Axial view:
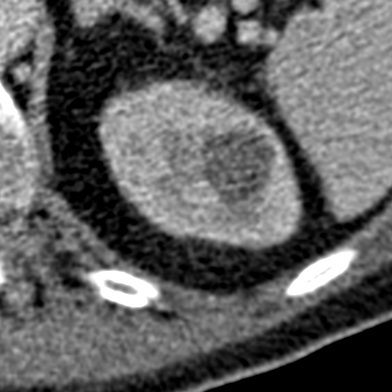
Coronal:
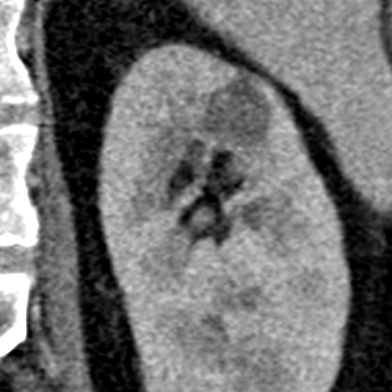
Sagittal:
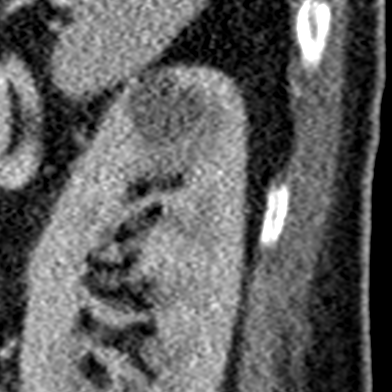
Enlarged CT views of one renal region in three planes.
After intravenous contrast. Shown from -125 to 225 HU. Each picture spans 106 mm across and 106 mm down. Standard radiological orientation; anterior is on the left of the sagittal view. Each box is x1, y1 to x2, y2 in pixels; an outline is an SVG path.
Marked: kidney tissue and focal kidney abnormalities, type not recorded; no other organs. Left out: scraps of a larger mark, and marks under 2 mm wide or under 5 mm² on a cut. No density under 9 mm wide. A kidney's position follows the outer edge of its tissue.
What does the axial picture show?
Left kidney x1=98 y1=78 x2=304 y2=253, at the level of its upper pole.
22 x 21 mm focal lesion of the left kidney, lateral part, at x1=197 y1=127 x2=275 y2=214; average density 5 HU, close to water in density.
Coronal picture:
Left kidney tissue: outline M170 44L196 48L246 73L245 78L234 80L213 93L205 102L204 111L199 120L201 131L214 139L221 149H201L190 152L179 165L176 178L170 186V190L174 194L193 202L185 207L175 208L172 211L183 234L189 240L206 241L226 224L248 211L243 208L221 204L222 200H235L243 197L250 189L231 170L224 149L251 150L265 142L270 120V108L262 93L265 89L289 110L304 150L328 192L341 230L345 261L352 288L340 344L339 366L330 391H147L146 374L133 329L132 317L118 282L108 241L103 231L100 211V180L105 139L117 92L123 85L128 71L139 59Z (partly outside the picture).
Focal lesion of the left kidney, lateral upper pole, 20 x 19 mm, at x1=197 y1=77 x2=273 y2=152.
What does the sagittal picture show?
Left kidney tissue: outline M174 67H204L224 74L234 84L248 118L245 156V234L242 261L236 274V311L231 319L228 359L220 377L218 391H23L20 382V360L24 328L27 321V275L33 249L64 198L66 182L79 169L89 153L96 132L105 115L121 100L128 99L127 108L139 137V144L146 150L173 148L184 140L200 139L210 131L211 111L204 103L201 95L195 91L177 90L173 81L158 77L162 70Z (cut off by the picture's edge).
The left kidney has a focal lesion of 24 x 20 mm, upper pole, at x1=125 y1=76 x2=214 y2=152.
The focal lesion at x1=197 y1=127 x2=275 y2=214 (axial), x1=197 y1=77 x2=273 y2=152 (coronal) and x1=125 y1=76 x2=214 y2=152 (sagittal) is one and the same: left kidney, lateral upper pole, 20 mm wide, 23 mm deep and 19 mm tall on these cuts.